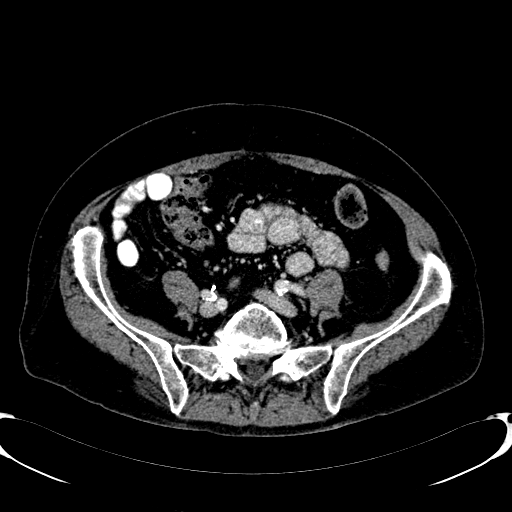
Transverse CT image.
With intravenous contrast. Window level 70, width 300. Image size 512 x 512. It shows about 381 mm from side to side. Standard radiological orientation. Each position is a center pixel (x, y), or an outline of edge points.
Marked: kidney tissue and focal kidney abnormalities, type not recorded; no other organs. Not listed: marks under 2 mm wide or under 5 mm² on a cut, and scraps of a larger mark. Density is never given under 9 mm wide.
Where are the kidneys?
No kidney is on this slice, which lies roughly 3 cm below the level of the kidney.
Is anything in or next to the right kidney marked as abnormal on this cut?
No.
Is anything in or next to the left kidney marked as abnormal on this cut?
No.